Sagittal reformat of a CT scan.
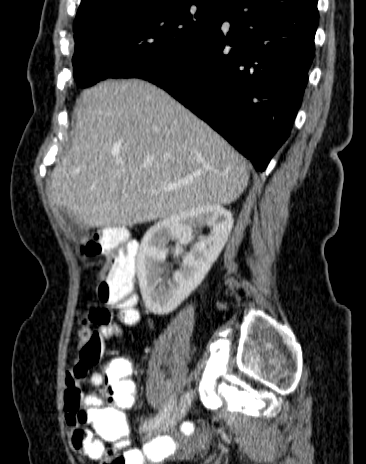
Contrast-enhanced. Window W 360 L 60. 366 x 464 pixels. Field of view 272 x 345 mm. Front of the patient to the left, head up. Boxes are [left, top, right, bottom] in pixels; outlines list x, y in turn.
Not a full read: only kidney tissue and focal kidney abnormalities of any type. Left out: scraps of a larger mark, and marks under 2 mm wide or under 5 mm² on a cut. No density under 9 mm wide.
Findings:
The right renal parenchyma is at [135, 204, 235, 318].
No focal abnormality is marked in the right kidney on this image.